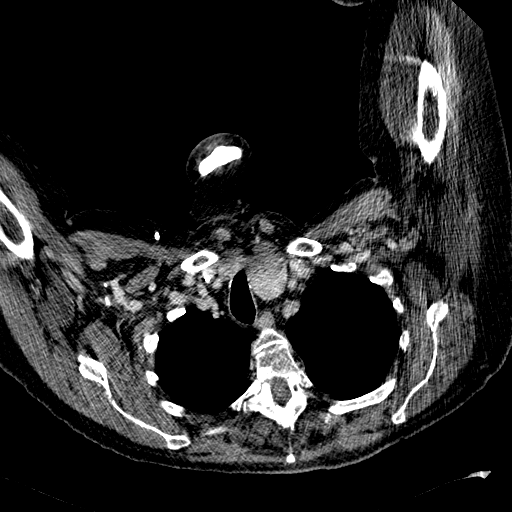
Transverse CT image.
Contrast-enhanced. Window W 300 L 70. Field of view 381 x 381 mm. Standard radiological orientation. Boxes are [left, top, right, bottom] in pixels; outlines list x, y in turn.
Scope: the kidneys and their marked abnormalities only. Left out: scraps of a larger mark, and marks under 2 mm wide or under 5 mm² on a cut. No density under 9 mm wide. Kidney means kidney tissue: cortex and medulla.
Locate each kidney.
No kidney is on this slice, which lies about 18 cm above the level of the kidneys.
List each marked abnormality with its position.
None.